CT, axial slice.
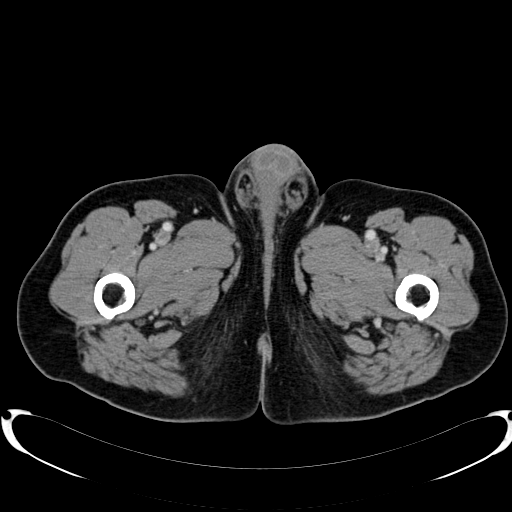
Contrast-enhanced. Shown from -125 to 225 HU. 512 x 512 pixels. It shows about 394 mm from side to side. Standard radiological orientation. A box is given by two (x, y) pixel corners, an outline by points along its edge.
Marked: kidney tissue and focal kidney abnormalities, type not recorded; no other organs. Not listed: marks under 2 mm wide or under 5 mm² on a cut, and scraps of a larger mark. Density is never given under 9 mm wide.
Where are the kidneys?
No kidney is on this slice, which lies roughly 26 cm below the level of the kidneys.
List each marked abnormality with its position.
None.